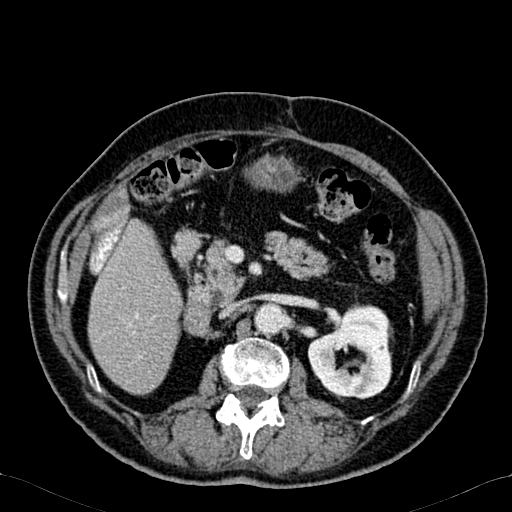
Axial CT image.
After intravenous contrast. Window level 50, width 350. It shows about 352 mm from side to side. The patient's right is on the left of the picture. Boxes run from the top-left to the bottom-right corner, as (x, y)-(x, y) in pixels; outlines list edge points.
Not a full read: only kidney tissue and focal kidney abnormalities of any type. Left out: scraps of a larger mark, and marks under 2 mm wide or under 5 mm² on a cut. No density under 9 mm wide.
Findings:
The right kidney is absent. The left renal parenchyma is at (306, 303)-(393, 401).
- 7 mm abnormality of the left kidney, posterior part, at (355, 383)-(366, 394).
- Abnormality of the left kidney, at (379, 344)-(386, 351); under 5 mm on this cut.